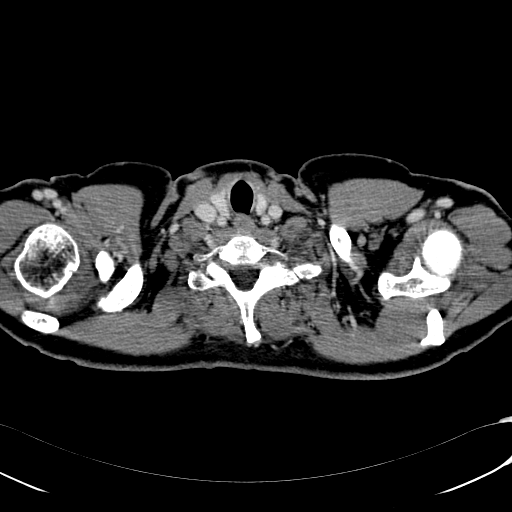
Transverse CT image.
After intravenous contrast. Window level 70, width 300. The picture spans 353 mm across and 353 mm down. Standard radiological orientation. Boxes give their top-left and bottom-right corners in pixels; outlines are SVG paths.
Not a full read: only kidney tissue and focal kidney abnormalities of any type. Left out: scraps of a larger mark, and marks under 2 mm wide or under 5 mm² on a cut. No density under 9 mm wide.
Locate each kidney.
No kidney is on this slice, which lies about 27 cm above the level of the kidneys.
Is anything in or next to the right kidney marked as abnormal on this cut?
No.
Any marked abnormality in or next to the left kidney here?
No.